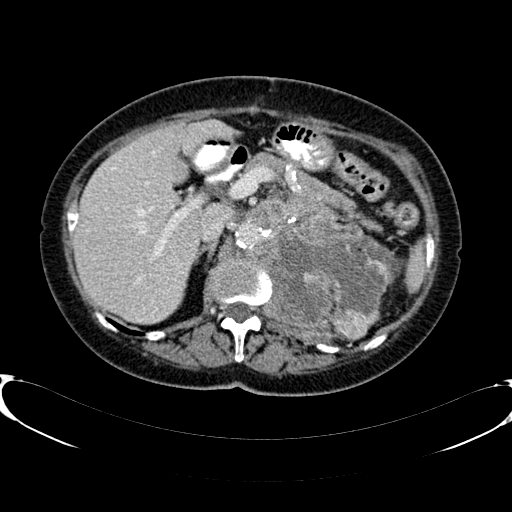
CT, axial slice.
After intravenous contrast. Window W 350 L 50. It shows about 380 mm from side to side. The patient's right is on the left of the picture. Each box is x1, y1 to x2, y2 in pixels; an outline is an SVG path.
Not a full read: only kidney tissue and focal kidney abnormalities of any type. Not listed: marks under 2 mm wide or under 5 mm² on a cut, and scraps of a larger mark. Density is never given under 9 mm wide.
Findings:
No kidney is on this slice, which lies less than 3 cm above the level of the kidney.